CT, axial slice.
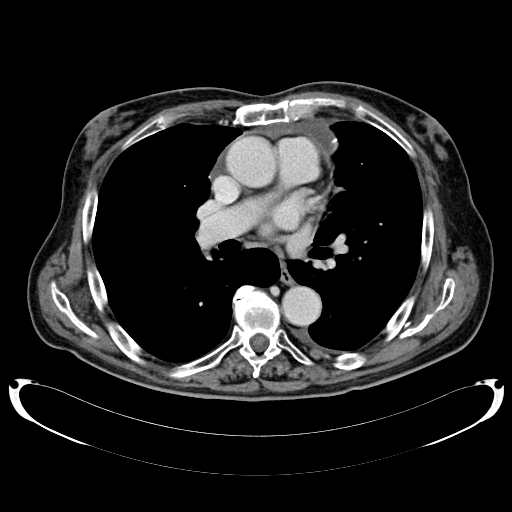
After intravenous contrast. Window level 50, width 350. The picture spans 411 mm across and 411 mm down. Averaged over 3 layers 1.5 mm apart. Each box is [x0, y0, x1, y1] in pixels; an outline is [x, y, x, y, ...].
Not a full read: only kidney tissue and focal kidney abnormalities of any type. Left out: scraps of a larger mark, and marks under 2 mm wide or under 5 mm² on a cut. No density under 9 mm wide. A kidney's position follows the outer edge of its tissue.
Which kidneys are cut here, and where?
The slice lies above the level of the kidneys, by about 14 cm; no kidney tissue is cut.
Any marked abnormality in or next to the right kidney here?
No.
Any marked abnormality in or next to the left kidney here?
No.